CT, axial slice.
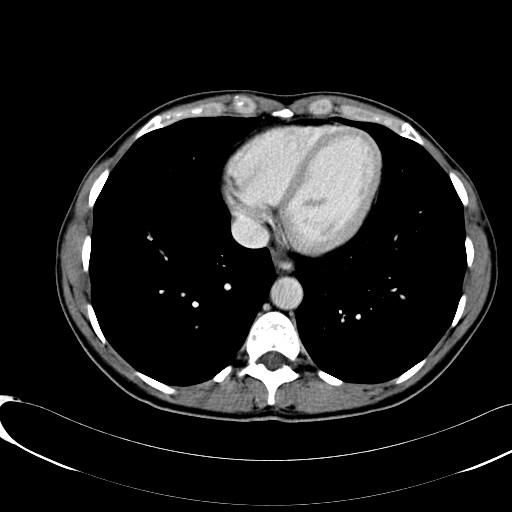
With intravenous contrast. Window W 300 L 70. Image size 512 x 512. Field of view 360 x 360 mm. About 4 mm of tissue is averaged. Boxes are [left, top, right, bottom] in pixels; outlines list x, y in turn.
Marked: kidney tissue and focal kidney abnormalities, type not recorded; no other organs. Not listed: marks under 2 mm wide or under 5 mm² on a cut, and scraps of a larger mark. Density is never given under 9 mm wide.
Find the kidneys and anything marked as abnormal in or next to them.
The slice lies above the level of the kidneys, by roughly 4 cm; no kidney tissue is cut.